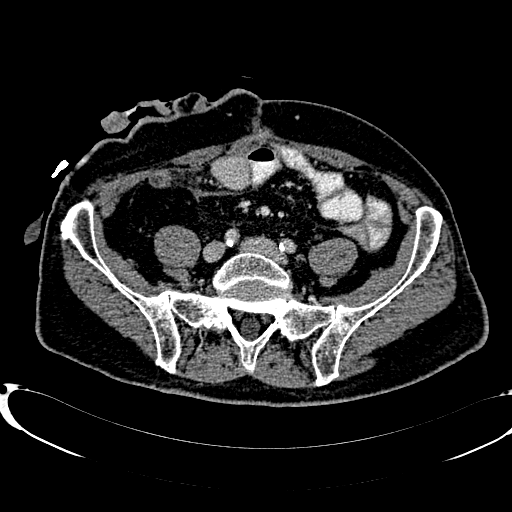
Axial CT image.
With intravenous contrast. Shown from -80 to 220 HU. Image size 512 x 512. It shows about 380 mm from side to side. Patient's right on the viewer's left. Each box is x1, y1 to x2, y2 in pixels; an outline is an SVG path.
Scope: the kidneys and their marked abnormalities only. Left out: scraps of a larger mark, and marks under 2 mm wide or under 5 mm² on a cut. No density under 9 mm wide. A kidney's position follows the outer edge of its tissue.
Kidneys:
This slice is about 4 cm below the level of the kidney and shows no kidney.